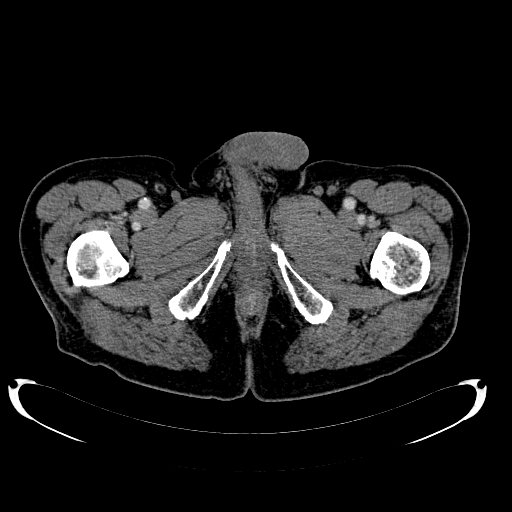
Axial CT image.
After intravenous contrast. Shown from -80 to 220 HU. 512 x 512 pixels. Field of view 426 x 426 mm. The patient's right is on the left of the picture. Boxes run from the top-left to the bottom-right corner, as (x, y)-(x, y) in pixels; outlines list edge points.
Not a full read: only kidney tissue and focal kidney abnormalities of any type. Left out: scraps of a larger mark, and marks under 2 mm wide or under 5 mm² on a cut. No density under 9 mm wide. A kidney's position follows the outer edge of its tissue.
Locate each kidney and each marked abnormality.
This slice is about 22 cm below the level of the kidneys and shows no kidney.